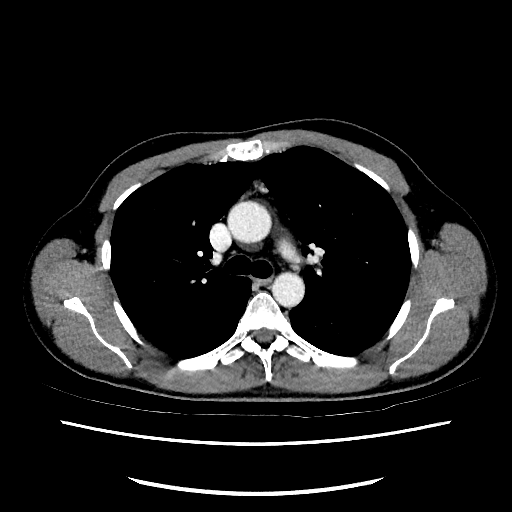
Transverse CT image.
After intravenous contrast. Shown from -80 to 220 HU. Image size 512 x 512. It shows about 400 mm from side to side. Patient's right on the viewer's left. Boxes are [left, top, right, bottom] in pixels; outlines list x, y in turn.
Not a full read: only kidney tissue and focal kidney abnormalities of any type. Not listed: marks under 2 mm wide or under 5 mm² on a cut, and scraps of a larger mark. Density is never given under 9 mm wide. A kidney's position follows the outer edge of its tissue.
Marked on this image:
No kidney is on this slice, which lies about 19 cm above the level of the kidneys.